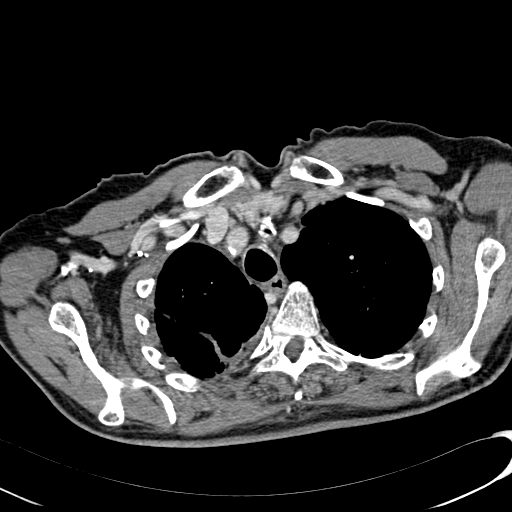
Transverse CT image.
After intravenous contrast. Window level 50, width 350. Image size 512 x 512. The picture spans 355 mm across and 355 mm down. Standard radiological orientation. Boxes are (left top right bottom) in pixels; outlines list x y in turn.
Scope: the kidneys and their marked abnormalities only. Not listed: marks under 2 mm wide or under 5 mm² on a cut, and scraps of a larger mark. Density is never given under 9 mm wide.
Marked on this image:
No kidney is on this slice, which lies about 22 cm above the level of the kidneys.